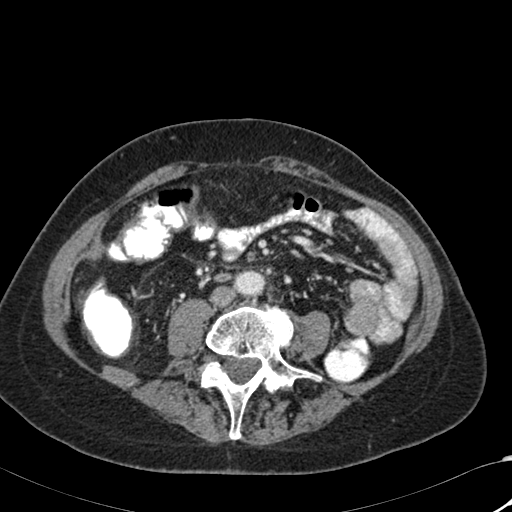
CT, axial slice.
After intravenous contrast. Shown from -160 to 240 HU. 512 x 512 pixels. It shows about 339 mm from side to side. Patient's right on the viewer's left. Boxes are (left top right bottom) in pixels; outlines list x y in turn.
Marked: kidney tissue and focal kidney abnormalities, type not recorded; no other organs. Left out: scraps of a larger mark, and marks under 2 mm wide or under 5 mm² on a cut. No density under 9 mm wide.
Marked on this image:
No kidney is on this slice, which lies less than 3 cm below the level of the kidney.